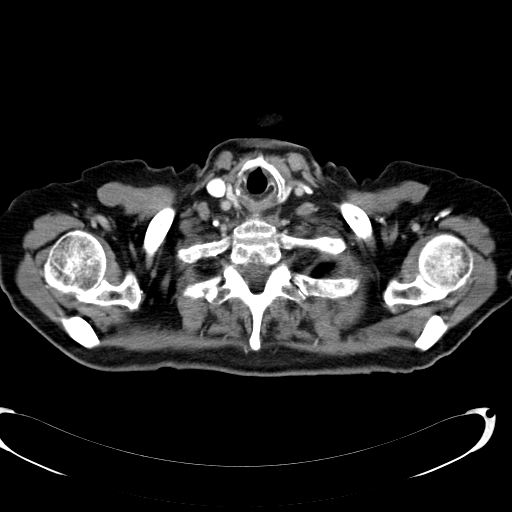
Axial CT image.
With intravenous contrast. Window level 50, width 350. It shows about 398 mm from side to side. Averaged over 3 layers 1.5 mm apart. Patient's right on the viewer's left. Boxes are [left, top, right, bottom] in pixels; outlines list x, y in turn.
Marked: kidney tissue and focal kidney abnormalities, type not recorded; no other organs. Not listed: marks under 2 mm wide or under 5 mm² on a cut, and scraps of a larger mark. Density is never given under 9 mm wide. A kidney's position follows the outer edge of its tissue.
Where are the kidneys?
This slice is roughly 25 cm above the level of the kidneys and shows no kidney.
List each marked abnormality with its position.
None.